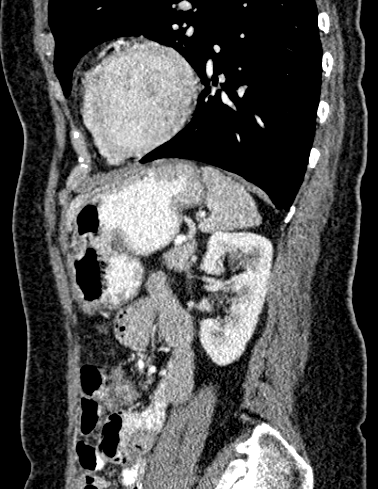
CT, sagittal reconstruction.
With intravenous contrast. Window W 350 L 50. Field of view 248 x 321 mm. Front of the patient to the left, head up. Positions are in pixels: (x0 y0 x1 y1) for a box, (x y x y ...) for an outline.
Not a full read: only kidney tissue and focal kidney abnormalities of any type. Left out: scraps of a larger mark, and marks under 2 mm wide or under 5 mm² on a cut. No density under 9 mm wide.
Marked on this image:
Left kidney (198 229 275 367).
The left kidney shows no marked focal abnormality here.